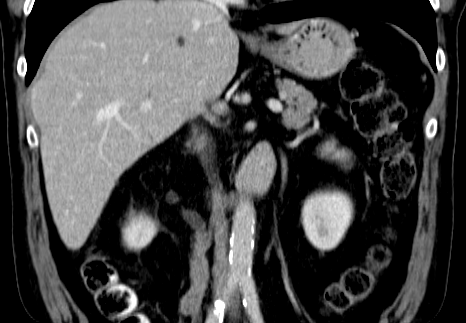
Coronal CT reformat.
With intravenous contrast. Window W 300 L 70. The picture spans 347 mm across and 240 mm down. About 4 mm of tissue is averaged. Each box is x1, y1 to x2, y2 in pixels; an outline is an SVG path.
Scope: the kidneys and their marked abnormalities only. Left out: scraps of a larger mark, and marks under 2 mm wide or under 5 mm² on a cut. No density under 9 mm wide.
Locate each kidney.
Right kidney tissue: outline M131 212H146L151 216H153L157 221V232L154 238L150 244L140 252L129 251L123 243L122 230Z. Left kidney tissue: outline M324 189H336L345 192L352 200L353 204L352 223L338 246L330 252H320L315 248L307 239L302 226L303 202L307 196L313 192Z.
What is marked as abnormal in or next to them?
No focal lesion is recorded in either kidney on this cut.